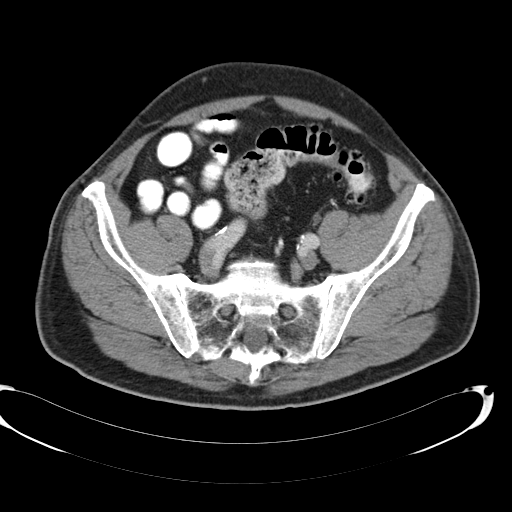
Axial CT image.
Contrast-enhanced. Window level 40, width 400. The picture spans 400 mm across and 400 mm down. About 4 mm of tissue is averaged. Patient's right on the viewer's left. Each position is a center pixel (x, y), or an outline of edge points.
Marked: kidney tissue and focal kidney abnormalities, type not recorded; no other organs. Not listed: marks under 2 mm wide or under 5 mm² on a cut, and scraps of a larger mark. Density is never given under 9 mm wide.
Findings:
No kidney is on this slice, which lies about 9 cm below the level of the kidney.